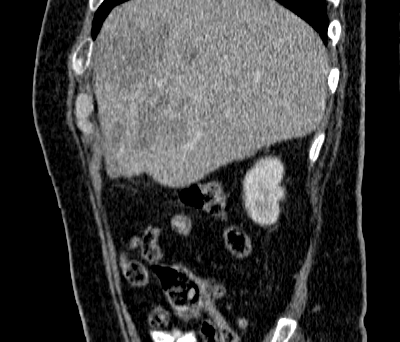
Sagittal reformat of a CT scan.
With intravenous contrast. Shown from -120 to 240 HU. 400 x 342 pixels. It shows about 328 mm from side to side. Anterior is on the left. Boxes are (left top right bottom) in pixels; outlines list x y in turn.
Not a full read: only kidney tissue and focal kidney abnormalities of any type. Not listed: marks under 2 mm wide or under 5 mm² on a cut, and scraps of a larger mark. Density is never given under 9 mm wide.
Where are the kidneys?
Right kidney tissue: outline (266 157 275 157 281 163 284 173 282 175 280 185 284 189 284 197 280 201 280 212 278 219 275 223 272 225 259 225 253 221 245 207 245 197 243 195 243 180 252 166 261 159 264 159).
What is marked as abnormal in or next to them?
The right kidney shows no marked lesion here.